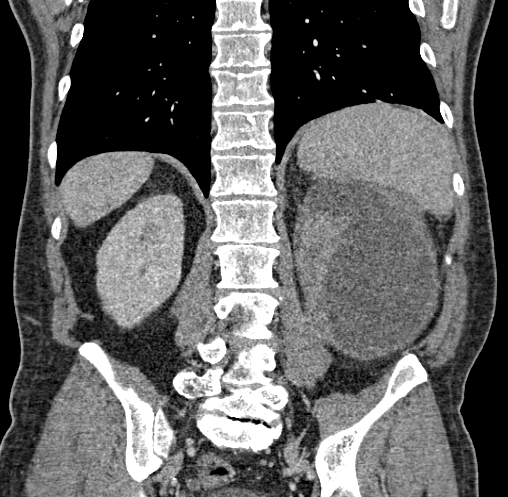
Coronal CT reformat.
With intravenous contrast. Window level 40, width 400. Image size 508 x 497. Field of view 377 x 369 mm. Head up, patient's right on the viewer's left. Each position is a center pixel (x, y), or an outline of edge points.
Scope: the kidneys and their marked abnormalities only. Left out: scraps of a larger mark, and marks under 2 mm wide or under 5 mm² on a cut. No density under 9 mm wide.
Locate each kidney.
Right kidney tissue: outline (165, 194) (175, 196) (179, 200) (185, 227) (179, 279) (174, 290) (157, 307) (150, 313) (145, 315) (142, 319) (134, 323) (120, 322) (117, 318) (116, 313) (105, 307) (103, 304) (103, 298) (97, 290) (96, 277) (99, 273) (97, 264) (98, 251) (103, 246) (105, 241) (121, 219) (134, 207) (146, 199). Left kidney tissue: in two parts, outline (306, 204) (308, 210) (331, 220) (337, 221) (343, 225) (343, 232) (339, 245) (334, 250) (330, 261) (323, 271) (319, 281) (322, 292) (327, 300) (327, 305) (322, 313) (328, 322) (328, 332) (332, 336) (332, 339) (327, 342) (323, 342) (318, 338) (310, 324) (308, 319) (308, 296) (305, 291) (301, 277) (293, 262) (294, 228) (298, 216) and outline (358, 183) (380, 186) (392, 190) (404, 196) (417, 207) (425, 215) (435, 254) (433, 255) (431, 248) (415, 228) (401, 216) (381, 203) (381, 200) (386, 194) (384, 192) (364, 188) (358, 186).
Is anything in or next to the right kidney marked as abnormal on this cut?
No. The right kidney shows no marked lesion here.
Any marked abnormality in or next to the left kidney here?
Yes. 137 mm lesion of the left kidney, outline (330, 182) (357, 183) (359, 186) (386, 192) (381, 202) (412, 224) (432, 249) (434, 257) (433, 274) (439, 292) (438, 305) (432, 321) (418, 339) (396, 352) (386, 356) (375, 358) (357, 358) (340, 352) (334, 346) (330, 346) (326, 342) (330, 340) (332, 337) (328, 333) (328, 323) (325, 320) (322, 312) (327, 304) (327, 302) (320, 288) (319, 279) (330, 259) (333, 250) (339, 244) (343, 230) (343, 226) (335, 221) (308, 211) (307, 200) (311, 192) (317, 185) (321, 183); attenuation near 10 HU, hypodense to the adjacent parenchyma (45 HU).